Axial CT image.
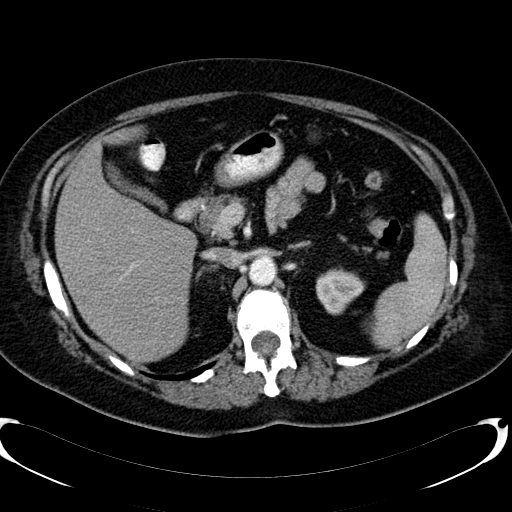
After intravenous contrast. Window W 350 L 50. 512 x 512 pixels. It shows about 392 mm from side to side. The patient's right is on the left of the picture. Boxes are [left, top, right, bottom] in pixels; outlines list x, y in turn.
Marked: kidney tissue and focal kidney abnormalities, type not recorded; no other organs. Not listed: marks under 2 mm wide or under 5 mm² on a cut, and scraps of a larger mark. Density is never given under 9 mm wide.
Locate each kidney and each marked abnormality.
No right kidney on this image. Left kidney [314, 268, 367, 316], at the level of its upper pole.
The left kidney shows no marked focal abnormality here.